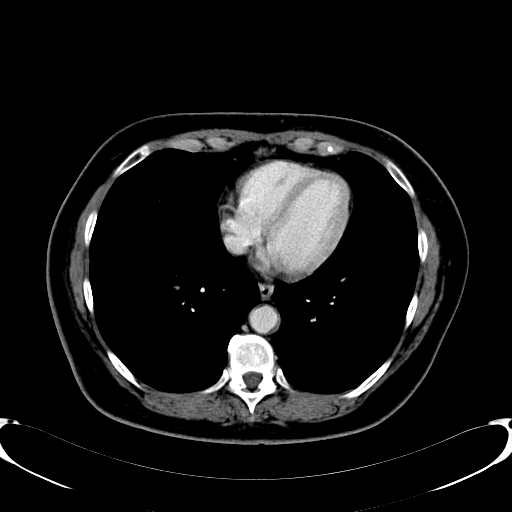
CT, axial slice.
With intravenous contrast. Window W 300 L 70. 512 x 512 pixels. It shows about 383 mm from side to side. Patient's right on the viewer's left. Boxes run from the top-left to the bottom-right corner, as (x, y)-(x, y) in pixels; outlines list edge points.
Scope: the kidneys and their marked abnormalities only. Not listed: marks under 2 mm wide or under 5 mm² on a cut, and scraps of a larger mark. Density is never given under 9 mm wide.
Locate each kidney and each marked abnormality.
The slice lies above the level of the kidneys, by about 9 cm; no kidney tissue is cut.